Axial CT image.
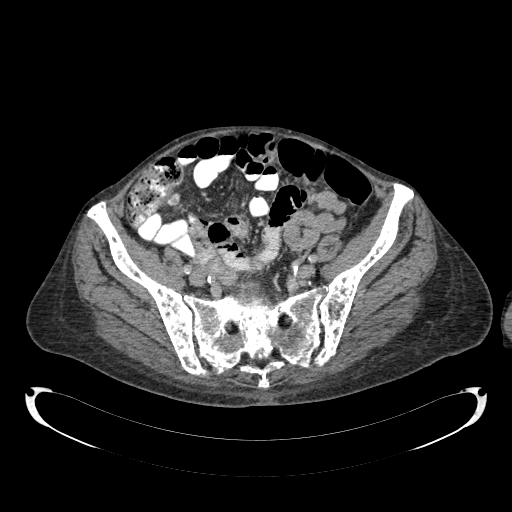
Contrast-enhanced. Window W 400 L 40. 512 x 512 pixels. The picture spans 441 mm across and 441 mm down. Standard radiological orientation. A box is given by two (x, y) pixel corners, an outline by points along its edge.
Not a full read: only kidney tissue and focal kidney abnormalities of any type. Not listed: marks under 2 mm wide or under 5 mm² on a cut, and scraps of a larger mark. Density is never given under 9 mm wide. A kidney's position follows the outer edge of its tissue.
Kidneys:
No kidney is on this slice, which lies roughly 3 cm below the level of the kidneys.